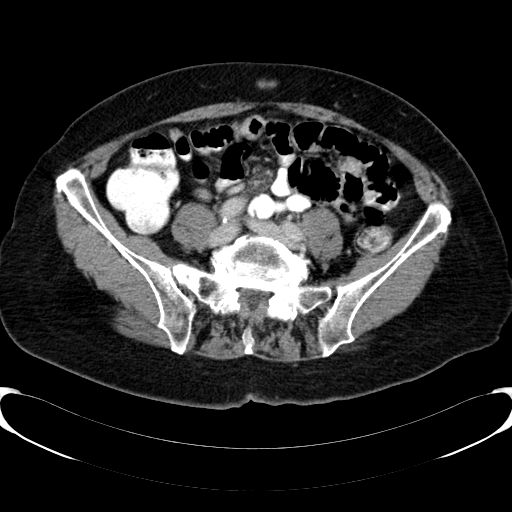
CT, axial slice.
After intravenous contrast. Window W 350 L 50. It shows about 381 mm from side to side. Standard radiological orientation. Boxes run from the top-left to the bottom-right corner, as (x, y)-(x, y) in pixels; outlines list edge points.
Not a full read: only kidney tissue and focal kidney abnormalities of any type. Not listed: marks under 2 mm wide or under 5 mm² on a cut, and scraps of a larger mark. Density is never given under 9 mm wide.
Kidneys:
The slice lies below the level of the kidneys, by less than 3 cm; no kidney tissue is cut.